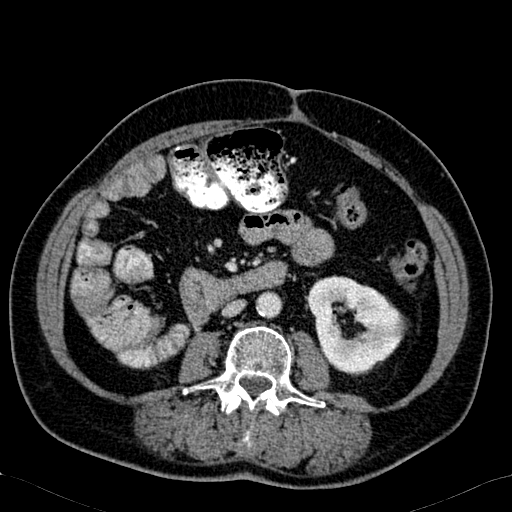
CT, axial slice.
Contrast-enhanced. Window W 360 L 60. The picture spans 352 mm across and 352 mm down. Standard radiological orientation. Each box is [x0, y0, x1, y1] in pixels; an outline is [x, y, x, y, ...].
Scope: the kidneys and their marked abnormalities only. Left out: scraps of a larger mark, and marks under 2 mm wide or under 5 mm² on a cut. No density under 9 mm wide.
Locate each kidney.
There is no right kidney. Left kidney tissue: [307, 275, 404, 375].
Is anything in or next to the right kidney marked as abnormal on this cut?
No.
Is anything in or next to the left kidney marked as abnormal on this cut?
Yes. Left renal focal lesion, at [399, 314, 411, 338]; only its edge is cut here.